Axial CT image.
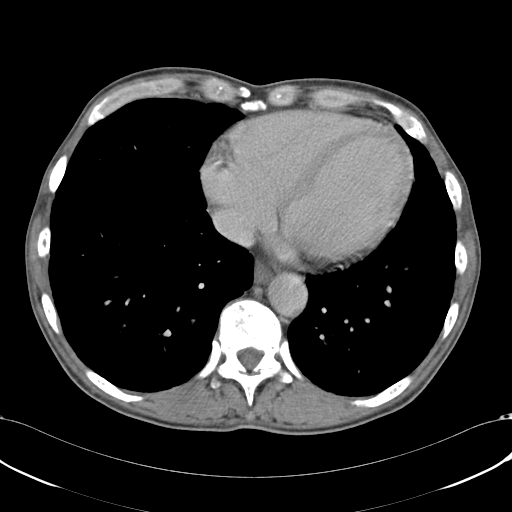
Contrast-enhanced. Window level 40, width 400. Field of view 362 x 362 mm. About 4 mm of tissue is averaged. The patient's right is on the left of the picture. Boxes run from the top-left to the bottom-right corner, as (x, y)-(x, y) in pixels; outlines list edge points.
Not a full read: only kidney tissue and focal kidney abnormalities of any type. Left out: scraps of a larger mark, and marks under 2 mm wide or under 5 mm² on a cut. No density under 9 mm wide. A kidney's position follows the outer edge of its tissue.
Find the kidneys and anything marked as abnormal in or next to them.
No kidney is on this slice, which lies about 6 cm above the level of the kidneys.